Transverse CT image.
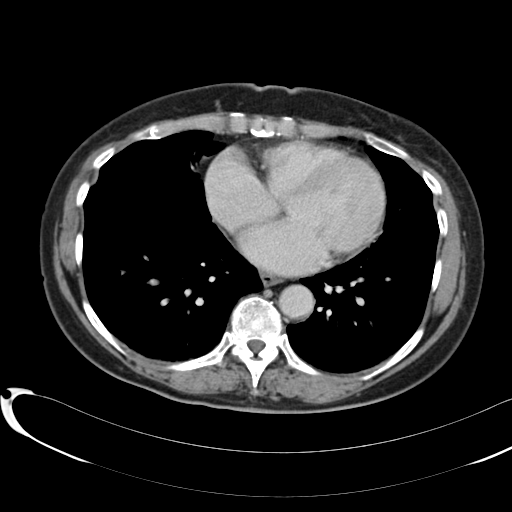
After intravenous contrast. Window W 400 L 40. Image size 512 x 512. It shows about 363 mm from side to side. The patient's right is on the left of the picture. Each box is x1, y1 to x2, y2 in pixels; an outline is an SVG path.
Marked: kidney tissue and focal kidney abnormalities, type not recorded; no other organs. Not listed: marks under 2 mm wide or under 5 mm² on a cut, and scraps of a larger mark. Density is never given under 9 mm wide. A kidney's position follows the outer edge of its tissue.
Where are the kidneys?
The slice lies above the level of the kidneys, by roughly 9 cm; no kidney tissue is cut.
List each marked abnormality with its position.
None.